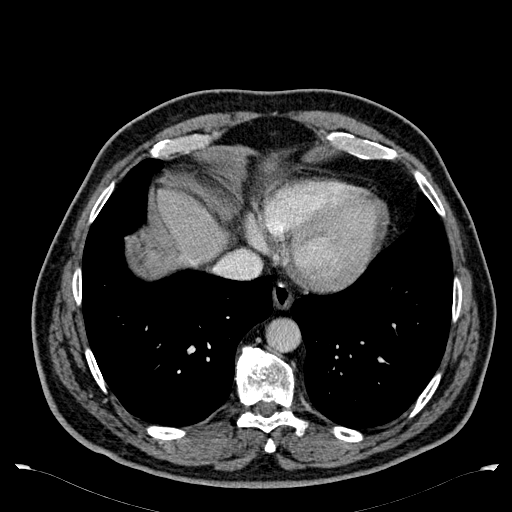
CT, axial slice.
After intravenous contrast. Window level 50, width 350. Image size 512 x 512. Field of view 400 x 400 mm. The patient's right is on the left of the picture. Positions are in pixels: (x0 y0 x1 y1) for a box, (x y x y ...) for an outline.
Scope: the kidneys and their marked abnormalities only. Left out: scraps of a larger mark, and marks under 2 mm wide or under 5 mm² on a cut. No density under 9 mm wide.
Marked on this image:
This slice is roughly 6 cm above the level of the kidneys and shows no kidney.